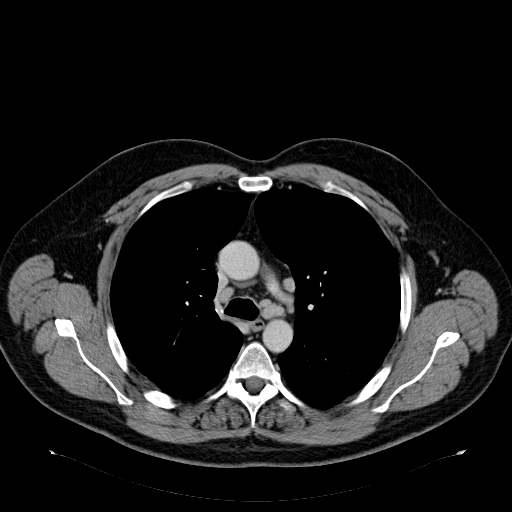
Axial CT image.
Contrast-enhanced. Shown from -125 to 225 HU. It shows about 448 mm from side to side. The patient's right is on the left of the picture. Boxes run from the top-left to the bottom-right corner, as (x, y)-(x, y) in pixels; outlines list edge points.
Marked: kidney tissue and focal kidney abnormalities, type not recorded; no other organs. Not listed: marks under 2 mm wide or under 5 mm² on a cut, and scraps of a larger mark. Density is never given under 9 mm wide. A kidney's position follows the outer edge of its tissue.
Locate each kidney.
The slice lies above the level of the kidneys, by roughly 19 cm; no kidney tissue is cut.
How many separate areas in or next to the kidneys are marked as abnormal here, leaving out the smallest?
None.